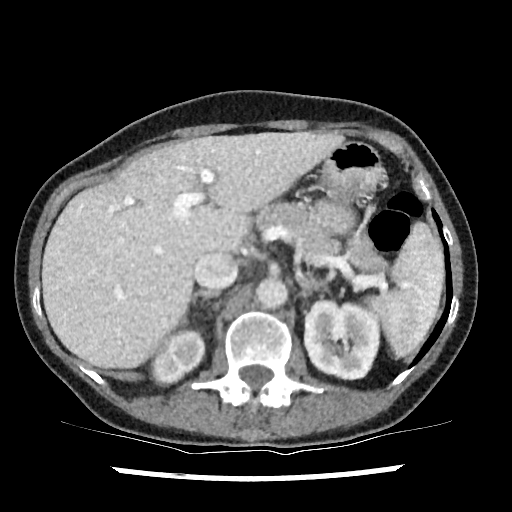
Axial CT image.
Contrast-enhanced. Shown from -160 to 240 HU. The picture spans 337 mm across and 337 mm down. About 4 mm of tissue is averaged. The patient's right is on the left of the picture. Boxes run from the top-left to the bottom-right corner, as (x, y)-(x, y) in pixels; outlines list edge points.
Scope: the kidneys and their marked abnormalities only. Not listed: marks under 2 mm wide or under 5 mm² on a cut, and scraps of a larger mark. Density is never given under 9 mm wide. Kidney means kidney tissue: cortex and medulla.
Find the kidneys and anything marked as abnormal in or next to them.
Right kidney tissue: (150, 331)-(207, 386); the slice crosses its upper pole. Left kidney tissue: (302, 300)-(382, 382), at the level of its upper pole.
No lesion is recorded in either kidney on this cut.